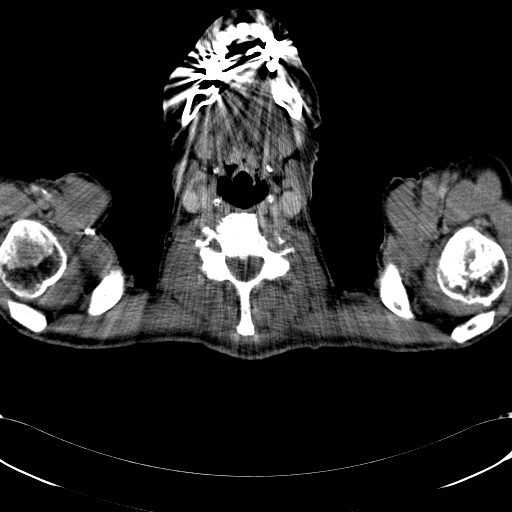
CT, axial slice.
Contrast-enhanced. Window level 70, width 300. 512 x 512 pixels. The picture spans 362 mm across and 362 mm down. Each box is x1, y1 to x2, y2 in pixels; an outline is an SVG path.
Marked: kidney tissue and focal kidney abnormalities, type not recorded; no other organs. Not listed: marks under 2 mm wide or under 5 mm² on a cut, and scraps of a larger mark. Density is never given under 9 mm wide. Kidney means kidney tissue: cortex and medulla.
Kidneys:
The slice lies above the level of the kidneys, by roughly 32 cm; no kidney tissue is cut.